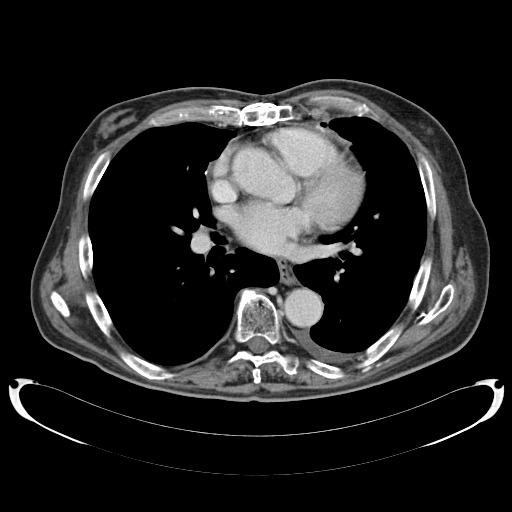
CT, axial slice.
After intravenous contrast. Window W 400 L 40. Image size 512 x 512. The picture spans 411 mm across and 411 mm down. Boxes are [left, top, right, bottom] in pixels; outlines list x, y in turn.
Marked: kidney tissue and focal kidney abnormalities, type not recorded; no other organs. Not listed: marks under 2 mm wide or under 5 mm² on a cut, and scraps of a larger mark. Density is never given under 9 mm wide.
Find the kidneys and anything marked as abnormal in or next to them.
This slice is roughly 12 cm above the level of the kidneys and shows no kidney.